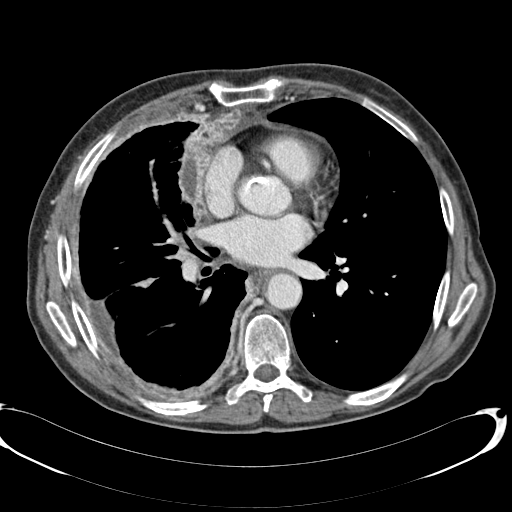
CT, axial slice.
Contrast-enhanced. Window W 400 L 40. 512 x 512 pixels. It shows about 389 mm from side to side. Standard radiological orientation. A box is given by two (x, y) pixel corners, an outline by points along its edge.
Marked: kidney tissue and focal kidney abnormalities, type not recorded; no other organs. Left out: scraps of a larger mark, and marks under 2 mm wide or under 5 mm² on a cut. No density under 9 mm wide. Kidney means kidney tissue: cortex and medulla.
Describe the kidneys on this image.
The slice lies above the level of the kidney, by roughly 12 cm; no kidney tissue is cut.